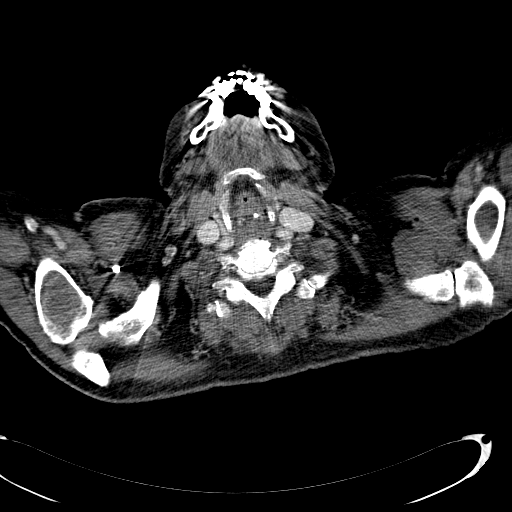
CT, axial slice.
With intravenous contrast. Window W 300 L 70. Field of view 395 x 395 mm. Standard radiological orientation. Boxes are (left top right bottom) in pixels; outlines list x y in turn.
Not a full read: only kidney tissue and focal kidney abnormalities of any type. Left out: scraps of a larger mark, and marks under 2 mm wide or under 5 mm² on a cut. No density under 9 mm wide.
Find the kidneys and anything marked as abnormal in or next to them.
This slice is about 27 cm above the level of the kidneys and shows no kidney.